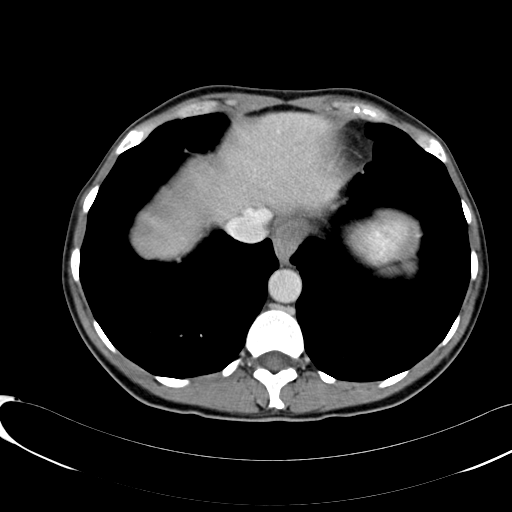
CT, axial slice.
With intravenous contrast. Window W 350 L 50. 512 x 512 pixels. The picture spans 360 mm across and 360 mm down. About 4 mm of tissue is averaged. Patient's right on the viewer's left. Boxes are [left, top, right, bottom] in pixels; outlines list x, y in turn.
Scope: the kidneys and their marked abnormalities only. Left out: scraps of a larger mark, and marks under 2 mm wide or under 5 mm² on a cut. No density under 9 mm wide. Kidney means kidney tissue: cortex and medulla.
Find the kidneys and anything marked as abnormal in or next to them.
No kidney is on this slice, which lies less than 3 cm above the level of the kidneys.